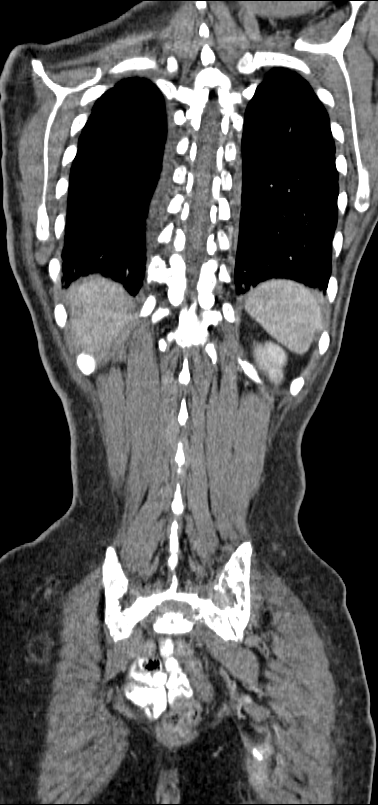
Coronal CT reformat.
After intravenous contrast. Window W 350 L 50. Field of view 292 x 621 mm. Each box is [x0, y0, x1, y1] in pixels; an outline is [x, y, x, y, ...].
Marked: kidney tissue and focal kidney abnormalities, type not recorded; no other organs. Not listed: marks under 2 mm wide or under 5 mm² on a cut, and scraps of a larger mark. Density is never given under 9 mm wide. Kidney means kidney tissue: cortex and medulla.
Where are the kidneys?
No right kidney on this image. The left renal parenchyma is at [251, 342, 288, 370].
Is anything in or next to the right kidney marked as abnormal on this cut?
No.
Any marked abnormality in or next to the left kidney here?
None to list on this cut.